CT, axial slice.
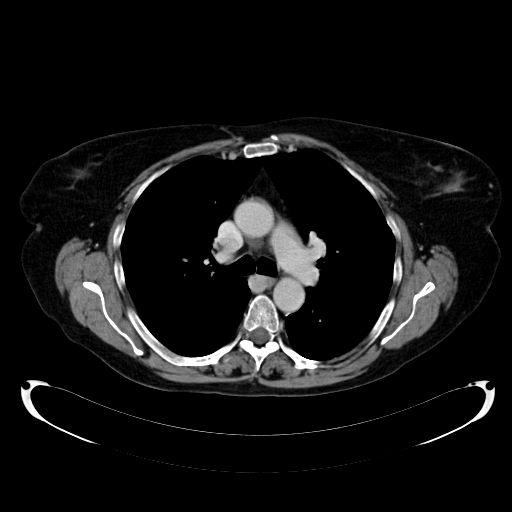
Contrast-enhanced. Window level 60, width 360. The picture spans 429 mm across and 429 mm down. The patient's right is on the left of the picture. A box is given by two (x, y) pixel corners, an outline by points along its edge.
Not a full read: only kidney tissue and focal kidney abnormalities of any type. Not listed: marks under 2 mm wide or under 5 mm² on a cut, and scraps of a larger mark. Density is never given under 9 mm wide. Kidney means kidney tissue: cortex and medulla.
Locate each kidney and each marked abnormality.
No kidney is on this slice, which lies about 15 cm above the level of the kidney.